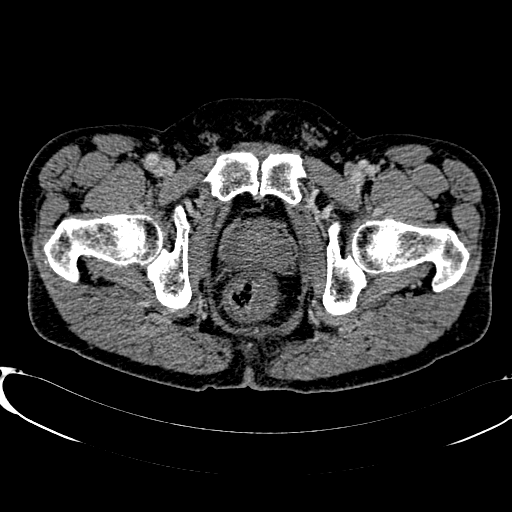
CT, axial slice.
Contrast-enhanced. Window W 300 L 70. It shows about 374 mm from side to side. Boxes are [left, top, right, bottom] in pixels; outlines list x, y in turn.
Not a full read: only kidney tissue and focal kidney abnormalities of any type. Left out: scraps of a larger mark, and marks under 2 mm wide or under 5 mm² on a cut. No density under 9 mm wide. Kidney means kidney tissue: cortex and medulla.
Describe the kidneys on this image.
The slice lies below the level of the kidneys, by about 21 cm; no kidney tissue is cut.